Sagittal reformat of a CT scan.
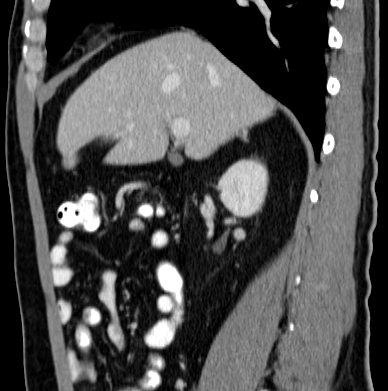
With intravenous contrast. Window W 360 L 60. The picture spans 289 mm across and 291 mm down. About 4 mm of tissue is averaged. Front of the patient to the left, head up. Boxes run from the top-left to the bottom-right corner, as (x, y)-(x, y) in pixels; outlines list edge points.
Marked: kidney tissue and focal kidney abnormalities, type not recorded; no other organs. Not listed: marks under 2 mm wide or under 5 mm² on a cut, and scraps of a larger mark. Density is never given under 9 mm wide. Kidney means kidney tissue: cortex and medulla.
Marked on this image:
Right kidney tissue: outline (243, 159) (252, 159) (257, 161) (265, 168) (267, 176) (267, 190) (265, 199) (256, 214) (251, 217) (236, 216) (228, 211) (220, 198) (220, 193) (218, 189) (219, 182) (224, 174) (233, 165).
No focal lesion is recorded in the right kidney on this cut.